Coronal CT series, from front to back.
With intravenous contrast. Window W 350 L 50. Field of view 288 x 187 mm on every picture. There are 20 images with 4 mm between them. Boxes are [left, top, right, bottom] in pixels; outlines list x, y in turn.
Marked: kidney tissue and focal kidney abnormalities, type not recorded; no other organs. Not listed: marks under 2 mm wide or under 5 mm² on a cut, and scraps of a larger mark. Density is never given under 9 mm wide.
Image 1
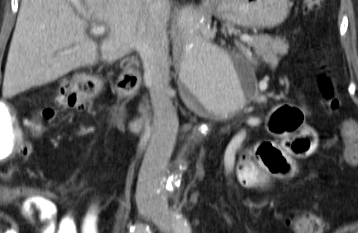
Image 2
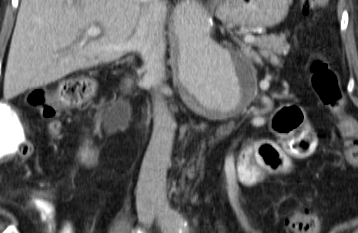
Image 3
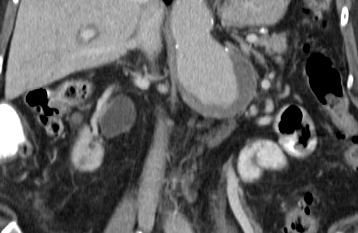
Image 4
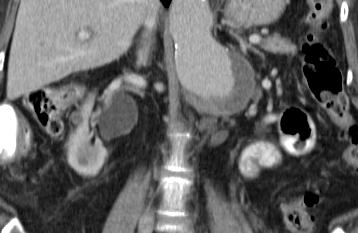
Right kidney: first seen on image 2. On image 3, right kidney [70, 127, 105, 174]. The right kidney has a focal lesion of 6 mm, anterior lower third, seen from image 2 to 3; on image 2 it is at [86, 141, 95, 150]. Focal lesion of the right kidney, anterior lower third, 8 mm, on images 3 to 4, widest on image 4 at [77, 157, 89, 167]. Another focal lesion on the right continues beyond image 4.
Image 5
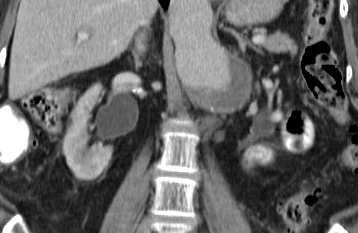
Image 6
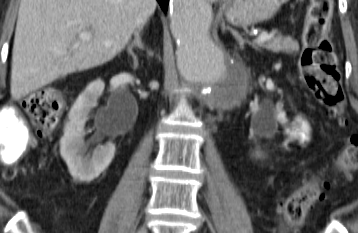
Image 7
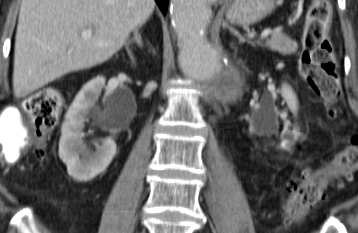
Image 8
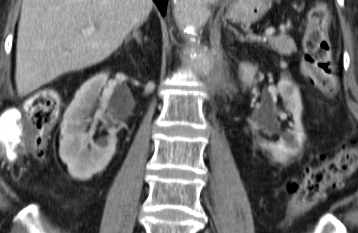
Left kidney: first seen on image 7. Image 8: right kidney [57, 69, 119, 183]. Focal lesion of the right kidney, anterior part, at the junction of the lower third and middle third, 15 mm, seen from image 3 to 5; on image 4 it is at [67, 109, 85, 127]; about 30 HU inside, lower than the kidney tissue beside it (about 105 HU). Focal lesion of the right kidney, anterior middle third, 7 mm, on image 6 at [85, 91, 91, 96]. Another focal lesion on the right continues beyond image 8. A focal lesion on the left continues beyond image 8.
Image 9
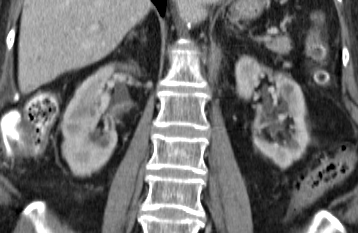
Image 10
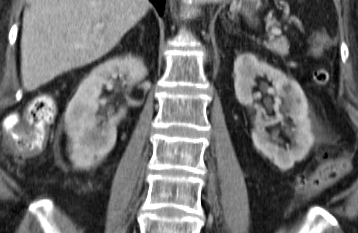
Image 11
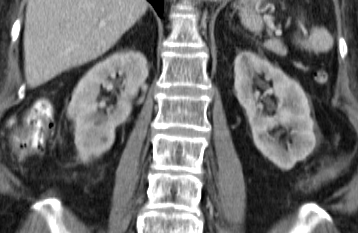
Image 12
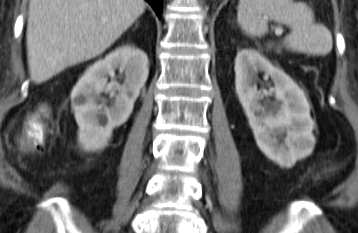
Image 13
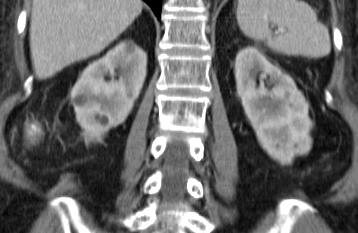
On image 13, right kidney outline [121, 41, 124, 41, 124, 51, 127, 54, 132, 54, 135, 50, 136, 44, 145, 52, 147, 57, 147, 71, 142, 89, 133, 104, 128, 116, 118, 128, 108, 131, 102, 142, 86, 142, 79, 128, 73, 110, 73, 105, 82, 106, 88, 99, 84, 93, 80, 93, 71, 98, 73, 87, 82, 72, 88, 65, 94, 60, 103, 56] and left kidney [233, 43, 314, 167]. 15 mm focal lesion of the left kidney, anterior lower third, on images 7 to 9, widest on image 8 at [281, 131, 299, 150]; mean about 20 HU, hypodense to the adjacent parenchyma (105 HU). The right kidney has a focal lesion of 8 mm, medial part, at the junction of the lower third and middle third, on images 8 to 9, widest on image 8 at [98, 138, 109, 148]. Focal lesion of the left kidney, anteromedial part, at the junction of the lower third and middle third, 6 mm, seen from image 8 to 9; on image 8 it is at [253, 133, 262, 140]. Focal lesion of the left kidney, anterolateral part, at the junction of the middle third and upper third, 8 mm, seen from image 8 to 9; on image 8 it is at [280, 72, 292, 79]. Focal lesion of the left kidney, lateral part, at the junction of the lower third and middle third, 8 mm, seen on image 10, [308, 109, 317, 120]. Left renal focal lesion, on image 10 at [295, 98, 301, 103]; under 5 mm on this cut. 10 mm focal lesion of the left kidney, anterolateral middle third, seen from image 8 to 10; on image 10 it is at [281, 80, 293, 94]. 6 mm focal lesion of the left kidney, medial upper third, seen on image 10, [231, 72, 237, 79]. Focal lesion of the right kidney, posterior lower third, 11 mm, seen from image 10 to 11; on image 11 it is at [88, 153, 104, 162]. Focal lesion of the right kidney, posteromedial part, at the junction of the lower third and middle third, 6 mm, on image 11 at [101, 136, 108, 144]. Focal lesion of the left kidney, medial part, at the junction of the lower third and middle third, 9 mm, seen on image 11, [257, 133, 265, 139]. Focal lesion of the left kidney, anteromedial upper third, on images 10 to 11, widest on image 11 at [241, 55, 250, 61]. The left kidney has a focal lesion of 8 mm, medial middle third, seen on image 12, [259, 122, 266, 127]. The left kidney has a focal lesion of 6 mm, medial middle third, on image 12 at [253, 111, 263, 118]. 6 mm focal lesion of the right kidney, medial upper third, seen from image 11 to 12; on image 11 it is at [144, 61, 154, 70]. The right kidney has a focal lesion of 13 mm, lateral middle third, seen from image 12 to 13; on image 13 it is at [71, 92, 89, 107]; average density 15 HU, near water density. Focal lesion of the right kidney, medial part, at the junction of the middle third and upper third, 7 mm, seen from image 12 to 13; on image 12 it is at [124, 90, 135, 99]. Focal lesion of the left kidney, lateral middle third, 6 mm, on images 12 to 13, widest on image 13 at [284, 92, 291, 97]. A further focal lesion on the right goes on past image 13. Another focal lesion on the left continues beyond image 13.
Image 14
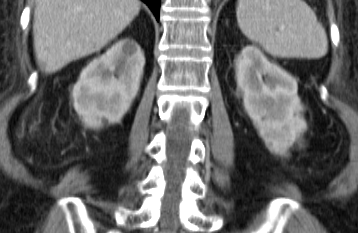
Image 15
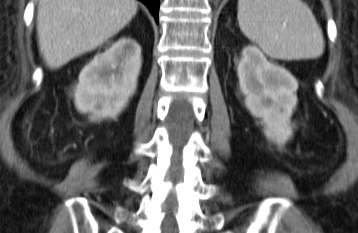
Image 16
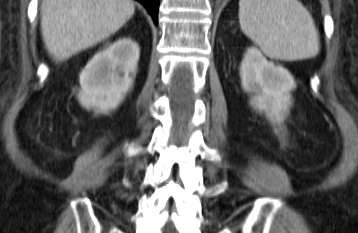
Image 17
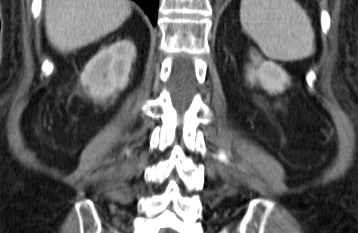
On image 17, right kidney outline [126, 39, 132, 42, 136, 50, 134, 60, 131, 63, 131, 70, 128, 74, 128, 84, 112, 100, 97, 101, 90, 95, 88, 87, 82, 85, 82, 71, 92, 57, 102, 48, 107, 47, 118, 40] and left kidney [245, 51, 292, 95]. 6 mm focal lesion of the left kidney, posterolateral lower third, seen from image 13 to 14; on image 14 it is at [291, 143, 299, 150]. The right kidney has a focal lesion of 6 mm, lateral upper third, on image 14 at [96, 55, 102, 60]. The right kidney has a focal lesion of 13 mm, posteromedial middle third, seen from image 12 to 14; on image 13 it is at [93, 113, 110, 127]. 5 mm focal lesion of the left kidney, posteromedial middle third, on image 14 at [261, 115, 267, 122]. The right kidney has a focal lesion of 14 mm, upper third, seen from image 13 to 15; on image 14 it is at [120, 38, 138, 57]; average density 30 HU, hypodense to the adjacent parenchyma (85 HU). 6 mm focal lesion of the right kidney, posterior middle third, on image 15 at [94, 102, 103, 111]. The left kidney has a focal lesion of 7 mm, medial part, at the junction of the middle third and upper third, on images 14 to 15, widest on image 14 at [236, 87, 246, 98]. Right renal focal lesion, posteromedial upper third, seen on image 16, [117, 72, 126, 78]. The right kidney has a focal lesion of 11 mm, upper third, seen from image 15 to 16; on image 15 it is at [101, 40, 116, 50]. 14 mm focal lesion of the right kidney, posteromedial upper third, on images 16 to 17, widest on image 17 at [127, 61, 136, 80]. Another focal lesion on the right continues beyond image 17.
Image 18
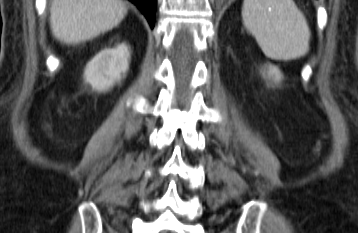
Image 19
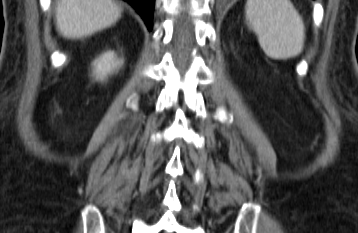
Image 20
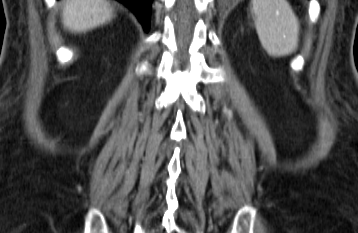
Focal lesion of the right kidney, posterolateral part, at the junction of the middle third and upper third, 17 mm, on images 14 to 18, widest on image 17 at [69, 83, 91, 98]; mean about 10 HU, darker than the nearby kidney tissue (about 110 HU). The right kidney has a focal lesion of 5 mm, posteromedial upper third, on image 18 at [119, 72, 126, 78]. Left kidney: last seen on image 18. The right kidney ends on image 19.
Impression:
Right kidney: about 13 cm long, about 130 mL of kidney tissue, 19 marked focal lesions seen on these images.
The left kidney measures about 10.5 cm from pole to pole (tissue volume about 100 mL), with 15 marked focal lesions seen on these images.